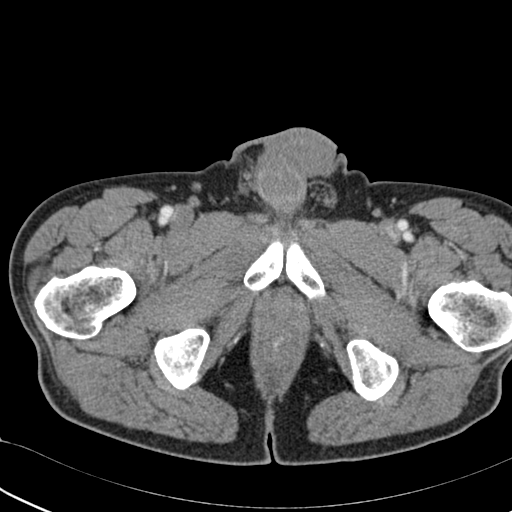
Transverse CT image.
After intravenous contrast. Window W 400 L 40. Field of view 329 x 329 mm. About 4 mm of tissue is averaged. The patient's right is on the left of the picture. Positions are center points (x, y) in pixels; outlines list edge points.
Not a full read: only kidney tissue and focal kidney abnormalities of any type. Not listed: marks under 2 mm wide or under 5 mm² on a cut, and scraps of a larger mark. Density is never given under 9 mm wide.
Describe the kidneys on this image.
The slice lies below the level of the kidney, by about 22 cm; no kidney tissue is cut.